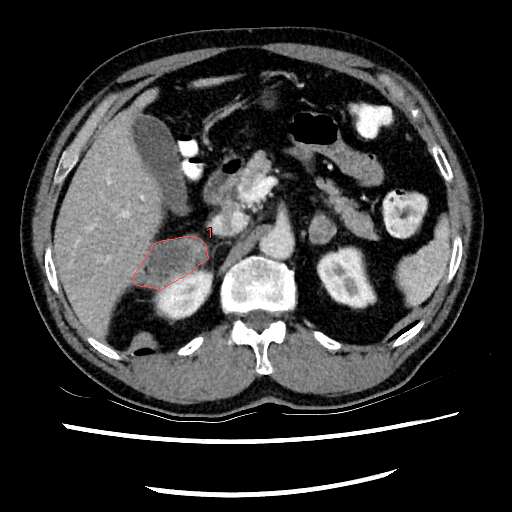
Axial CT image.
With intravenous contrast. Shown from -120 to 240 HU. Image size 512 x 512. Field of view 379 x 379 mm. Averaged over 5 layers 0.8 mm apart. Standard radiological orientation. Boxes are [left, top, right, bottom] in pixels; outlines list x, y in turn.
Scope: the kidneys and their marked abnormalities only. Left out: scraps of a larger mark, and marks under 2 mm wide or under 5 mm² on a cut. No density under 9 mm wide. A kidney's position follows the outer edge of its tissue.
Right kidney tissue: outline [192, 272, 206, 272, 210, 275, 211, 280, 210, 289, 199, 307, 191, 314, 180, 318, 172, 317, 160, 311, 157, 305, 157, 298, 161, 290, 173, 281, 180, 279]. Left kidney [315, 247, 378, 310]; the slice crosses its upper pole.
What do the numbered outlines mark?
1. Mass next to the right kidney, 58 x 30 mm, probably adrenal; mean about 45 HU, darker than the nearby kidney tissue (about 165 HU).